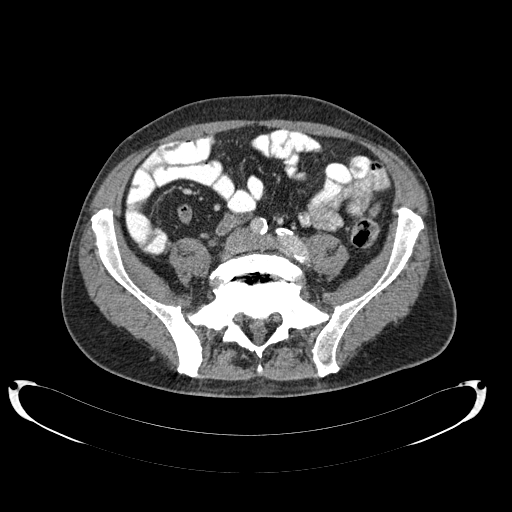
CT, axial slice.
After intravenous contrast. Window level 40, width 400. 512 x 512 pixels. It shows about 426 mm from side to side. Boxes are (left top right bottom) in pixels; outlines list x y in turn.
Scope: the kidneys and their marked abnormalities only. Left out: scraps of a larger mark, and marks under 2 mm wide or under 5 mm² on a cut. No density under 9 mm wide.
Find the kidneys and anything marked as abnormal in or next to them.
The slice lies below the level of the kidneys, by about 5 cm; no kidney tissue is cut.